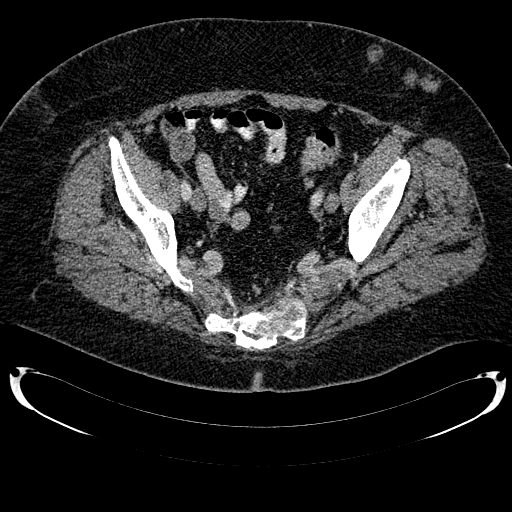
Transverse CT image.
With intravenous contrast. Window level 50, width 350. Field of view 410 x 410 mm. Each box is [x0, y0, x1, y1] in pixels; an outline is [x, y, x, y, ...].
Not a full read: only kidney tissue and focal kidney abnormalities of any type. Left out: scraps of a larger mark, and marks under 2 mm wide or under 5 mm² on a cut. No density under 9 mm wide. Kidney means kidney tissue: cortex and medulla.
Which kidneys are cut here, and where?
The slice lies below the level of the kidney, by about 10 cm; no kidney tissue is cut.
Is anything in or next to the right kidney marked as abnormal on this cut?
No.
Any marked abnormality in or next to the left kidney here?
No.